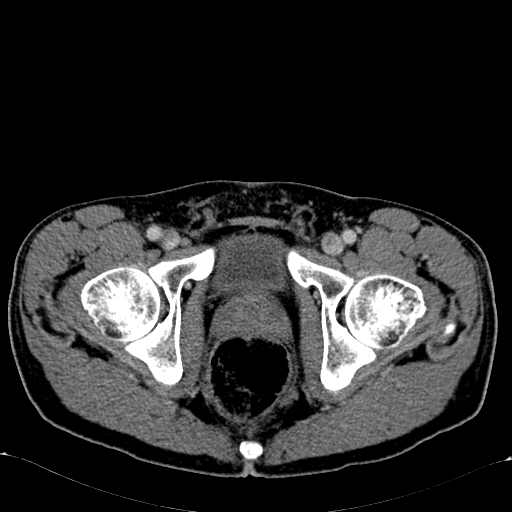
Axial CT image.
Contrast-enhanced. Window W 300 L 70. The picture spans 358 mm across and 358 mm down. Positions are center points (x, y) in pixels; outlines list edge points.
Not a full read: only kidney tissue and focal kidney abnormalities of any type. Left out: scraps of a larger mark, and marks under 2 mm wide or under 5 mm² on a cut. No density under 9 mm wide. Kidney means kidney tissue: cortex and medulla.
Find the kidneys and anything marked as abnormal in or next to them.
The slice lies below the level of the kidney, by about 18 cm; no kidney tissue is cut.